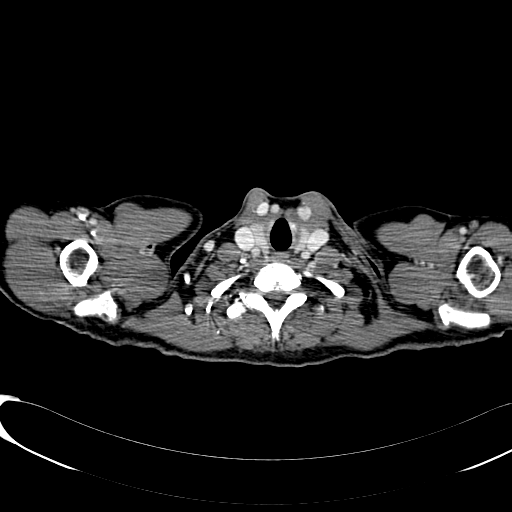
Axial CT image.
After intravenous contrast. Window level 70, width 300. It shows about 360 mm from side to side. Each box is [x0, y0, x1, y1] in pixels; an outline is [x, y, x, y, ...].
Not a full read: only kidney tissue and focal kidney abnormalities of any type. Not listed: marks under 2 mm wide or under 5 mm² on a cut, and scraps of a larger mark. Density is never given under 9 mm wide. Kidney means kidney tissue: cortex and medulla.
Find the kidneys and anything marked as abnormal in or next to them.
This slice is roughly 26 cm above the level of the kidneys and shows no kidney.